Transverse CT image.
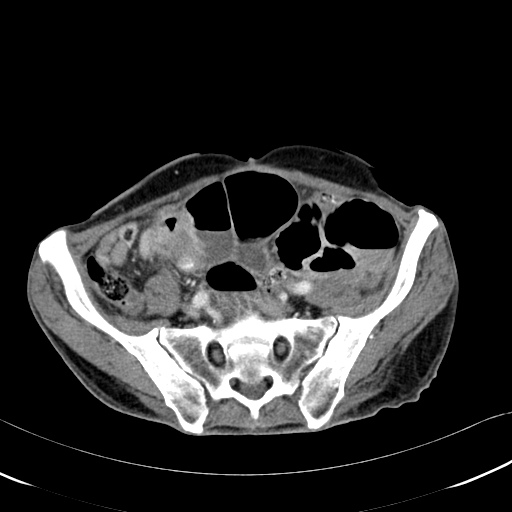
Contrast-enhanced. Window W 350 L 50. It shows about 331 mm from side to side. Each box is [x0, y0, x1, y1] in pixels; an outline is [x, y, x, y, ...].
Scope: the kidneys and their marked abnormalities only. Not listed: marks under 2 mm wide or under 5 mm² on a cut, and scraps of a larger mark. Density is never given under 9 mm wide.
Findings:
The slice lies below the level of the kidneys, by roughly 11 cm; no kidney tissue is cut.